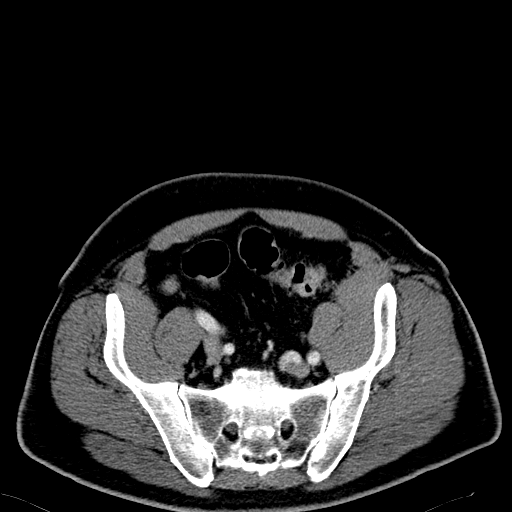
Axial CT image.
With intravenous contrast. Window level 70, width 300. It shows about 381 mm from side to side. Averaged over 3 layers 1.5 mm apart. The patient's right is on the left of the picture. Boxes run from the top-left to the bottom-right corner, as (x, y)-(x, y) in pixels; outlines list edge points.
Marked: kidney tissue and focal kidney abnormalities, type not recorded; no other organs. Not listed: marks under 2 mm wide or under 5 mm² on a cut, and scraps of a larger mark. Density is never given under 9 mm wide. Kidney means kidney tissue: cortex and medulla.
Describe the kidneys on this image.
The slice lies below the level of the kidneys, by about 12 cm; no kidney tissue is cut.